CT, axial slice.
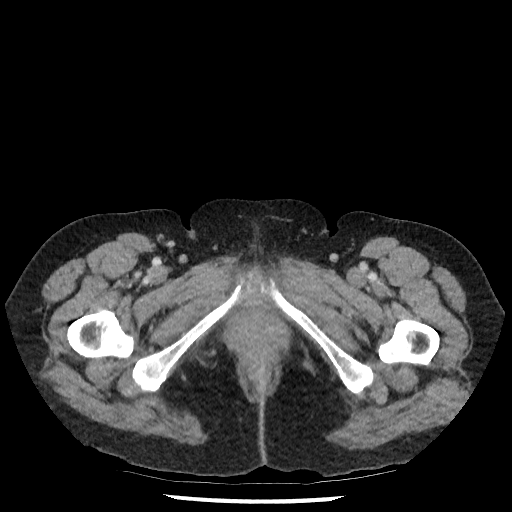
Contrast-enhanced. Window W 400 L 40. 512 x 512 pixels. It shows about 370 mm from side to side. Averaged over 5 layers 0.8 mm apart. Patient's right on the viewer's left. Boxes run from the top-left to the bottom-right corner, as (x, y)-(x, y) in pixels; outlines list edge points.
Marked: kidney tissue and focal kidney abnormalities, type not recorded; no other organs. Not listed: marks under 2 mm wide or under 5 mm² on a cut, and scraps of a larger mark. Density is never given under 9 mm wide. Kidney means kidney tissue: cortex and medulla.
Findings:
This slice is roughly 20 cm below the level of the kidneys and shows no kidney.